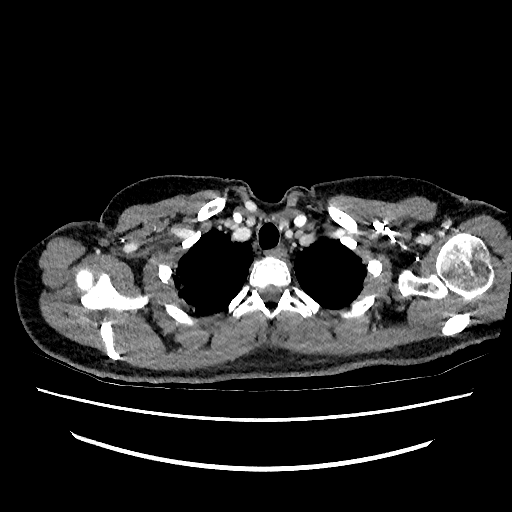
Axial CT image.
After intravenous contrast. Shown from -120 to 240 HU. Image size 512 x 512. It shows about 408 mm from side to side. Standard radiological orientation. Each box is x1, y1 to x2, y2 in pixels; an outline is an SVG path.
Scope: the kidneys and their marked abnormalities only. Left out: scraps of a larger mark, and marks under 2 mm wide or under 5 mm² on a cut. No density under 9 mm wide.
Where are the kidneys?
The slice lies above the level of the kidneys, by roughly 24 cm; no kidney tissue is cut.
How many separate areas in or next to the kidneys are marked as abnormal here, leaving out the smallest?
None.